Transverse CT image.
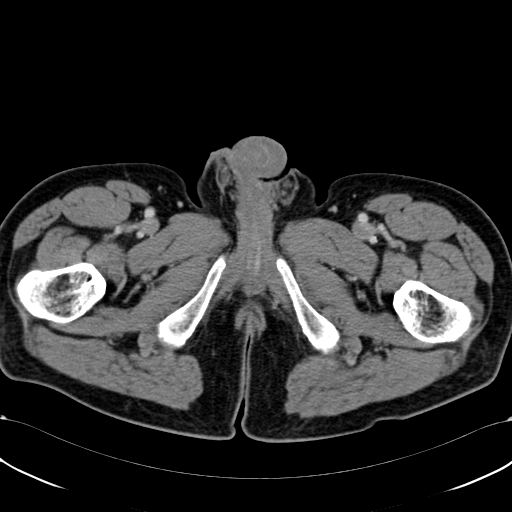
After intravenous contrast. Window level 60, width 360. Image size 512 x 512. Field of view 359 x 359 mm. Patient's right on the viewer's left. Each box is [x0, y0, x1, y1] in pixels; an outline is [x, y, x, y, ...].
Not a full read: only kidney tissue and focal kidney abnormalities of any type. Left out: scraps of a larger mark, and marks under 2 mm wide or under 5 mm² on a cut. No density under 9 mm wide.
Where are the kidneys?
This slice is about 22 cm below the level of the kidneys and shows no kidney.
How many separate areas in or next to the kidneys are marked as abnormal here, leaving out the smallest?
None.